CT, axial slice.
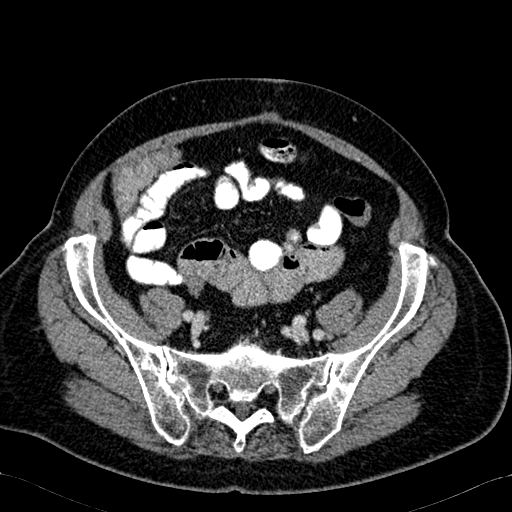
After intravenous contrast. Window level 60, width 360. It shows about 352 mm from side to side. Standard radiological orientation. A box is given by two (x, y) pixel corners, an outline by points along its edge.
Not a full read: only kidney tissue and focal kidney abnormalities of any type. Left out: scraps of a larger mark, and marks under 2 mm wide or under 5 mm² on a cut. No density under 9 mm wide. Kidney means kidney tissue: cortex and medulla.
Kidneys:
No kidney is on this slice, which lies roughly 7 cm below the level of the kidney.